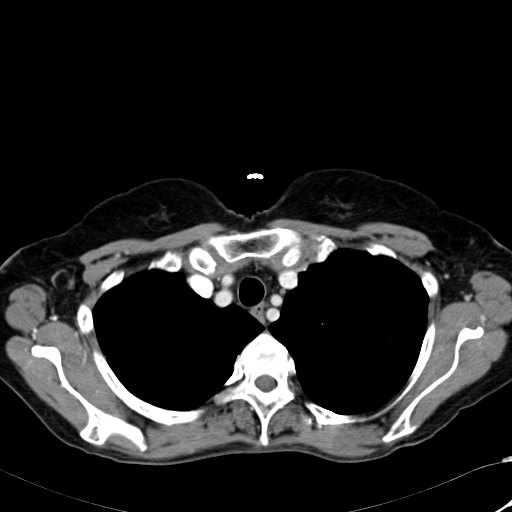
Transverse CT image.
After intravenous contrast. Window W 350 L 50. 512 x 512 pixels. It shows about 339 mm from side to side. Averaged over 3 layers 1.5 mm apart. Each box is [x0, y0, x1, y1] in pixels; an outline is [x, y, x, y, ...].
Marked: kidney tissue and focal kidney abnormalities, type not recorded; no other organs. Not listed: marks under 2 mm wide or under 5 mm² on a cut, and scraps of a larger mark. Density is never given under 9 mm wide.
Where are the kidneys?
No kidney is on this slice, which lies about 23 cm above the level of the kidney.
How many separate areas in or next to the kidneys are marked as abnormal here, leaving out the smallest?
None.